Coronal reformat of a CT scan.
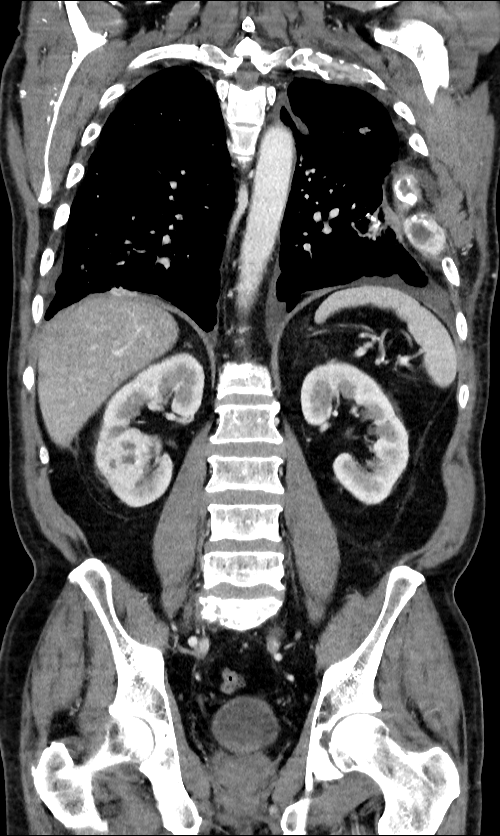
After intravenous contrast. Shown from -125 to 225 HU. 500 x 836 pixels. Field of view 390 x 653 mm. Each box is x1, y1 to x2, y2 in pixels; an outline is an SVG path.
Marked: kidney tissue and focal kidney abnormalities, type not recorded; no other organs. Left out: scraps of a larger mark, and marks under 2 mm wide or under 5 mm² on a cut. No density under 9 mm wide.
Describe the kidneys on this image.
Right kidney tissue: x1=94 y1=352 x2=206 y2=510. Left kidney x1=299 y1=359 x2=411 y2=506.
| Finding | Site and notes | Size | Density | Location |
|---|---|---|---|---|
| focal lesion, right kidney | seen only at its margin on this cut | - | - | x1=110 y1=453 x2=136 y2=468 |
| focal lesion, right kidney | - | 8 mm | - | x1=123 y1=443 x2=136 y2=451 |